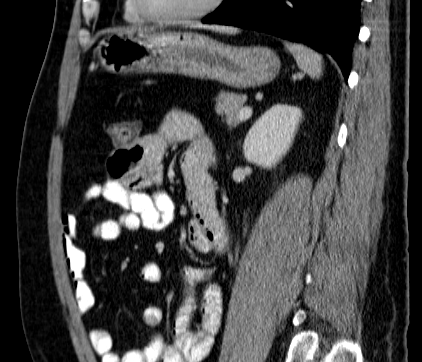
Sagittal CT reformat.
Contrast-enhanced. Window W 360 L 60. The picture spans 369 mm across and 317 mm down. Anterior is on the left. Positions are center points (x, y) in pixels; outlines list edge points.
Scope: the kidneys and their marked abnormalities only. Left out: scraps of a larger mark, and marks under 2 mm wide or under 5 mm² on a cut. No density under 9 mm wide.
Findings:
Left kidney tissue: outline (277, 103) (286, 103) (289, 105) (296, 106) (301, 110) (301, 117) (295, 131) (293, 140) (288, 149) (272, 167) (265, 168) (245, 157) (244, 143) (249, 130) (264, 113).
No focal abnormality is marked in the left kidney on this image.